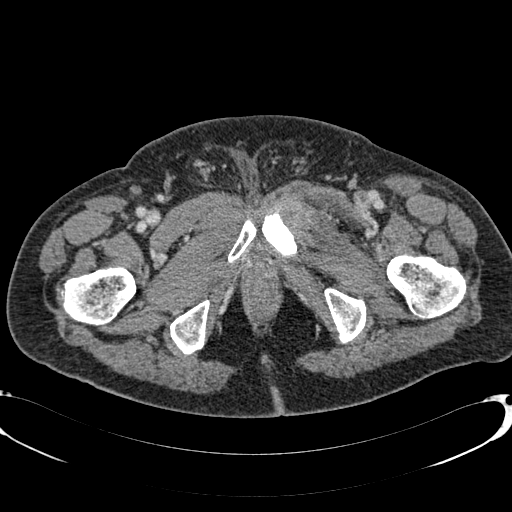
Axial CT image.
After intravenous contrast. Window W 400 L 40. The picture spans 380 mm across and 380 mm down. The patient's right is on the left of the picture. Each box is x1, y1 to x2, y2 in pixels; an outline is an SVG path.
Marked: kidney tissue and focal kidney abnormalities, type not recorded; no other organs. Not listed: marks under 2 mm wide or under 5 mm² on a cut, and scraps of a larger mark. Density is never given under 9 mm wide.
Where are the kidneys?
This slice is roughly 21 cm below the level of the kidneys and shows no kidney.
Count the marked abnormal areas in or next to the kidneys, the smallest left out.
None.